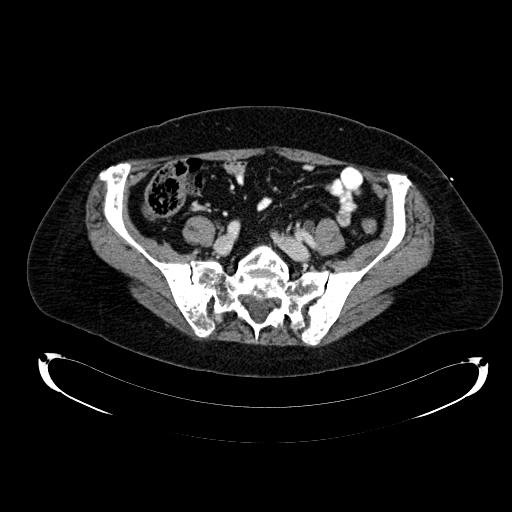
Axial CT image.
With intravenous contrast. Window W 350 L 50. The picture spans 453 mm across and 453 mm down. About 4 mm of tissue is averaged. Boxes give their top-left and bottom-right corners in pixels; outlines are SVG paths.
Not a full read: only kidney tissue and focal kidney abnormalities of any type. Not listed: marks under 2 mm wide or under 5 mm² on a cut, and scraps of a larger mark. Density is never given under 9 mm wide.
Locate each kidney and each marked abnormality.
No kidney is on this slice, which lies about 6 cm below the level of the kidneys.